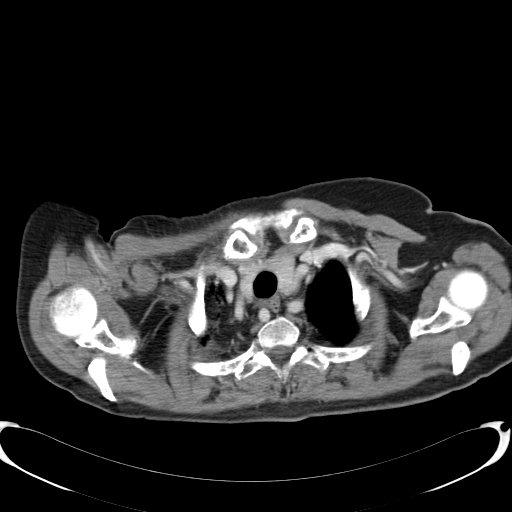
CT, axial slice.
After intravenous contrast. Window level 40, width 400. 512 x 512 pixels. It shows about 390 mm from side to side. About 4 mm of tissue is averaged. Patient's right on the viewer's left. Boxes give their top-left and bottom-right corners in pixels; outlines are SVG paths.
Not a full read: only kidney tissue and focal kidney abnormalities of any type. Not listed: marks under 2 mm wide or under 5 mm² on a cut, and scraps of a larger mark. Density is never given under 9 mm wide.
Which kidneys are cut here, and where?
This slice is roughly 25 cm above the level of the kidney and shows no kidney.
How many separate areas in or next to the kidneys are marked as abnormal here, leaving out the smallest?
None.